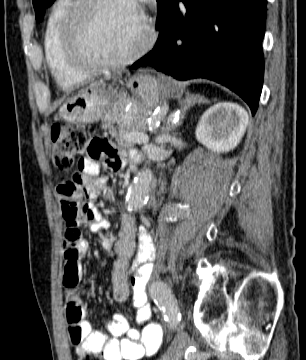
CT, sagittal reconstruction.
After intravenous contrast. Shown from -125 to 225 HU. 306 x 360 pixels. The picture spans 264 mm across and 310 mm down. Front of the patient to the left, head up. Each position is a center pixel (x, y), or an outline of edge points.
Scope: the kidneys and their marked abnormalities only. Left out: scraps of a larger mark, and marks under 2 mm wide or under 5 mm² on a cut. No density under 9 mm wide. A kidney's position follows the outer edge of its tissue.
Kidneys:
Left kidney tissue: outline (218, 101) (233, 101) (241, 105) (243, 108) (245, 108) (249, 115) (249, 122) (245, 136) (241, 140) (239, 145) (228, 153) (212, 152) (205, 146) (203, 146) (202, 143) (199, 143) (195, 136) (196, 127) (203, 113).
The left kidney shows no marked focal abnormality here.